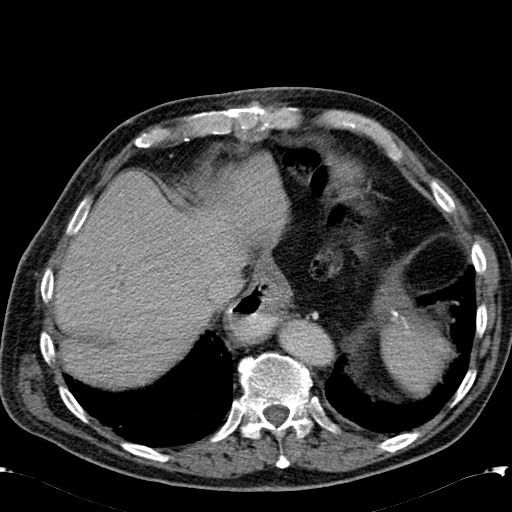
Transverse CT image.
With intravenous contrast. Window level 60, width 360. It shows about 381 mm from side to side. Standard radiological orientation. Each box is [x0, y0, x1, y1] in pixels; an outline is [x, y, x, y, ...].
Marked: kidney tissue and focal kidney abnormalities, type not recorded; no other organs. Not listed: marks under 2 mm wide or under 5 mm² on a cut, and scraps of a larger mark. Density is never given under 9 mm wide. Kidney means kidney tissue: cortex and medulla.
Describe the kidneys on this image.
This slice is roughly 4 cm above the level of the kidneys and shows no kidney.